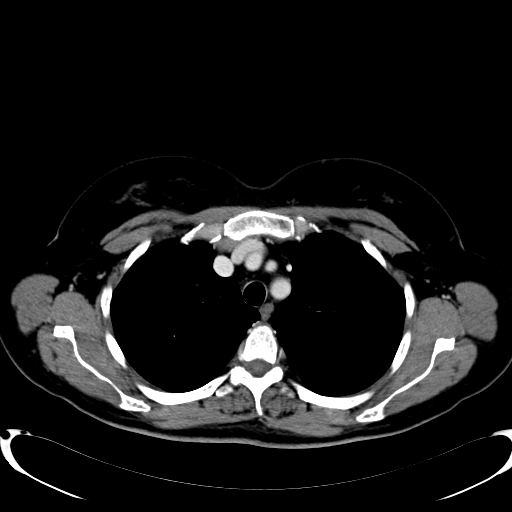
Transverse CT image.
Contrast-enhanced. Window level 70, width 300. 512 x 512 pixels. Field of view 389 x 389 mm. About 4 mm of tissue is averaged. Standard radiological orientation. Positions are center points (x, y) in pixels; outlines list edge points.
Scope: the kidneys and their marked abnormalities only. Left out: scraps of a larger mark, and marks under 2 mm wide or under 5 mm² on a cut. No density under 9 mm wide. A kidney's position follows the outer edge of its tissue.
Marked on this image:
The slice lies above the level of the kidneys, by roughly 19 cm; no kidney tissue is cut.